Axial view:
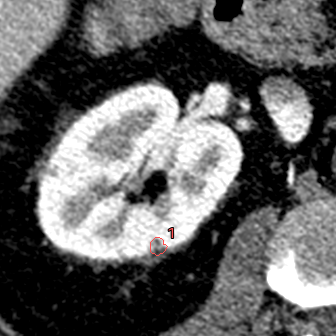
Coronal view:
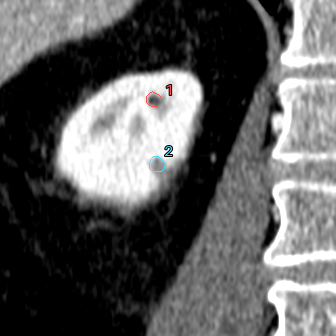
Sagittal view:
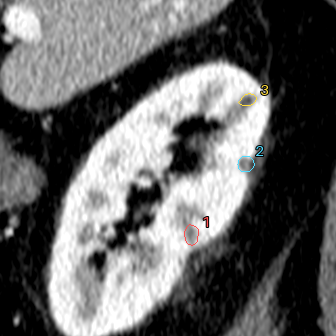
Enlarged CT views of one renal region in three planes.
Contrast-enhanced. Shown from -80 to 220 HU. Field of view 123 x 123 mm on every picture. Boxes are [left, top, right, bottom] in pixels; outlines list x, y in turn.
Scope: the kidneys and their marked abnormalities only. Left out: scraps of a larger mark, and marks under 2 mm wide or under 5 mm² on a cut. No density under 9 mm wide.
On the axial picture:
Right kidney [34, 81, 247, 263], cut through its mid portion.
1. 5 mm abnormality of the right kidney, posterior part.
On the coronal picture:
Right kidney [53, 68, 205, 214].
1. Right renal abnormality, smaller than 5 mm in this plane.
2. 5 mm abnormality of the right kidney, medial part.
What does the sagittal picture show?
The right renal parenchyma is at [45, 56, 274, 335].
1. Abnormality of the right kidney, posterior mid portion, 6 mm.
2. The right kidney has an abnormality of 5 mm, posterior part.
3. Abnormality of the right kidney, posterior upper pole, 6 mm.
The abnormality at [150, 237, 168, 256] (axial), [149, 156, 166, 172] (coronal) and [237, 156, 255, 172] (sagittal) is one and the same: right kidney, posterior upper pole, transverse 5 mm, AP 5 mm, craniocaudal 4 mm.